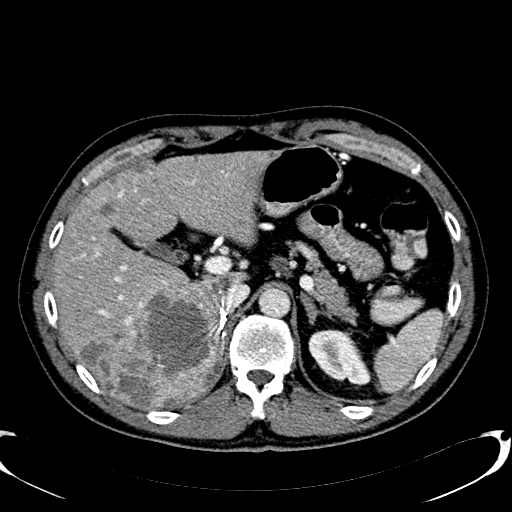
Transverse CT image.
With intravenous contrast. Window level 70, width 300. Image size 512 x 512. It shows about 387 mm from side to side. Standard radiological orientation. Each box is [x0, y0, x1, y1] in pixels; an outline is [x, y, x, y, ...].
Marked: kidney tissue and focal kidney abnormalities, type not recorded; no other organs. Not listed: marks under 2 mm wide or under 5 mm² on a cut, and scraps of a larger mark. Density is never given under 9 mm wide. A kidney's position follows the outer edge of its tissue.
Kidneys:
No right kidney on this image. The left renal parenchyma is at [308, 329, 372, 387], at the level of its upper pole.
No focal abnormality is marked in the left kidney on this image.